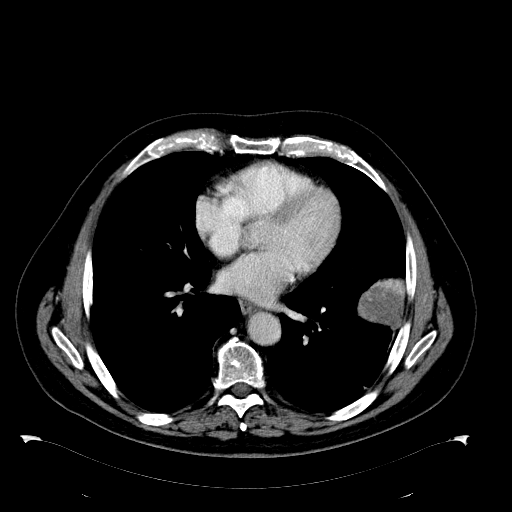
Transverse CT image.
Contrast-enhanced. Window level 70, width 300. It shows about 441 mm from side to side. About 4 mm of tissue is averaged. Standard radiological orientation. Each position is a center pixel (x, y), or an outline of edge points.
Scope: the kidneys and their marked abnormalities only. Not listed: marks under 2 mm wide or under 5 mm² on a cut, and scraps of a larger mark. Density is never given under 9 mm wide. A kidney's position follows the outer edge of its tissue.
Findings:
The slice lies above the level of the kidneys, by about 9 cm; no kidney tissue is cut.